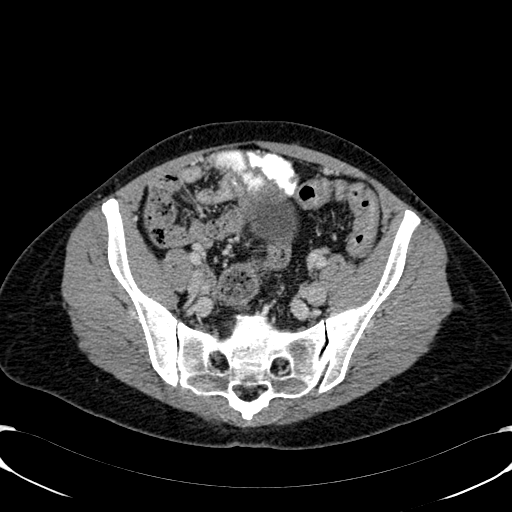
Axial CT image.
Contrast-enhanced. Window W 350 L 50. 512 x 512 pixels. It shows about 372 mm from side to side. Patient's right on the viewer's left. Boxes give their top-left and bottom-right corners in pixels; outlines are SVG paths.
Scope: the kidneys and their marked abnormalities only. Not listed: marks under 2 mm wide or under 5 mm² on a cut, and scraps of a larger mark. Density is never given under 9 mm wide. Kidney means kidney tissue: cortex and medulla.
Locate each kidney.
This slice is roughly 8 cm below the level of the kidneys and shows no kidney.
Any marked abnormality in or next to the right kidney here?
No.
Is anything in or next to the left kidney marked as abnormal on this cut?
No.